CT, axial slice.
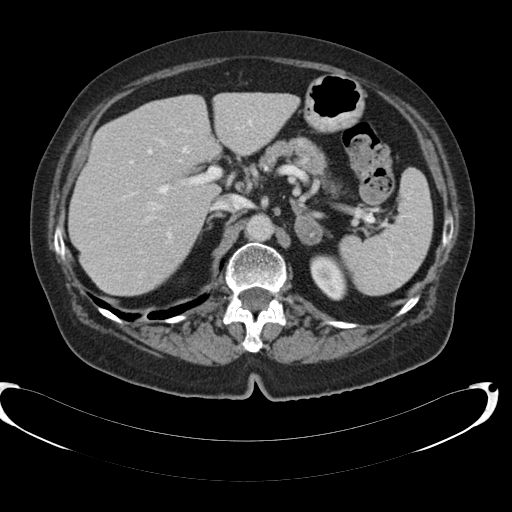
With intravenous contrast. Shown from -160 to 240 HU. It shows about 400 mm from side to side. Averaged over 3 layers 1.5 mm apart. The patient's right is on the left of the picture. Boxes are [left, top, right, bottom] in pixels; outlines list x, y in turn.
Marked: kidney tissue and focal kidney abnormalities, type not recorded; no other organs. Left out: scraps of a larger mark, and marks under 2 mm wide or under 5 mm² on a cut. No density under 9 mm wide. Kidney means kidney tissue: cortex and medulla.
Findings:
The right kidney ends at about this level. The left renal parenchyma is at [309, 255, 346, 302], at the level of its upper third.
The left kidney shows no marked abnormality here.